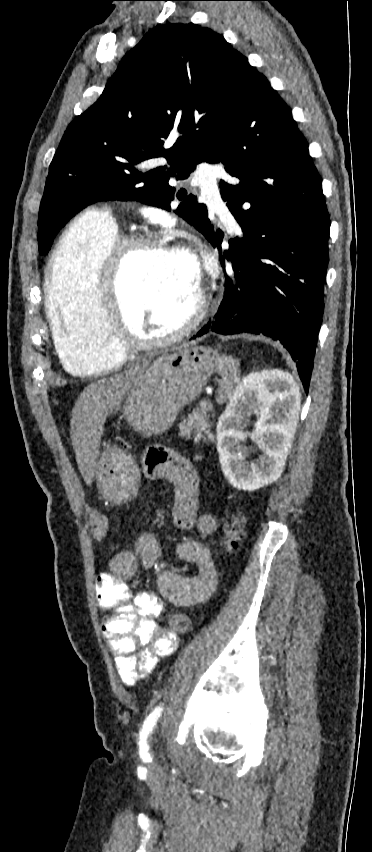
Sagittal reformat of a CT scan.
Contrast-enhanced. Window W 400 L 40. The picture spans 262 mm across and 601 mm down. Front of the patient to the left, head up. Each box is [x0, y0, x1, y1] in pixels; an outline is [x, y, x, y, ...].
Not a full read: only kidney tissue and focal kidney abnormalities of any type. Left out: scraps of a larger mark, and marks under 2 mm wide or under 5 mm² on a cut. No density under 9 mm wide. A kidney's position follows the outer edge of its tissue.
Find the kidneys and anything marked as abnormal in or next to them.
Left kidney tissue: [214, 368, 302, 492].
No focal lesion is recorded in the left kidney on this cut.